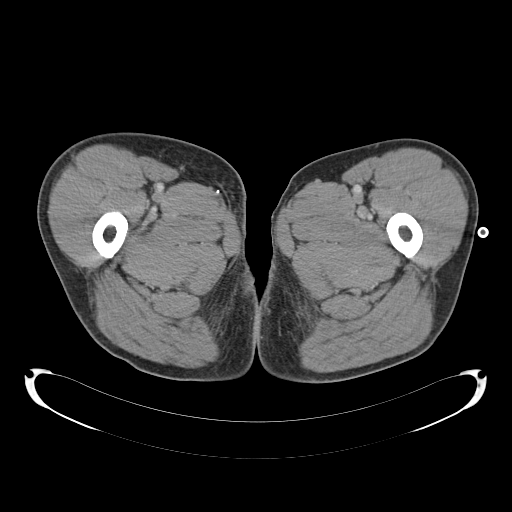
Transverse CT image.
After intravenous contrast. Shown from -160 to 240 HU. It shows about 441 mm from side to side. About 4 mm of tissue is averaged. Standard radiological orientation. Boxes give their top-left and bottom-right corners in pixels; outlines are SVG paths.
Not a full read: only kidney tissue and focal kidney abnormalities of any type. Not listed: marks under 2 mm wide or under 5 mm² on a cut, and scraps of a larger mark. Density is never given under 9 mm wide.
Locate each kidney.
The slice lies below the level of the kidneys, by about 24 cm; no kidney tissue is cut.
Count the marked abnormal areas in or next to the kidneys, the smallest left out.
None.